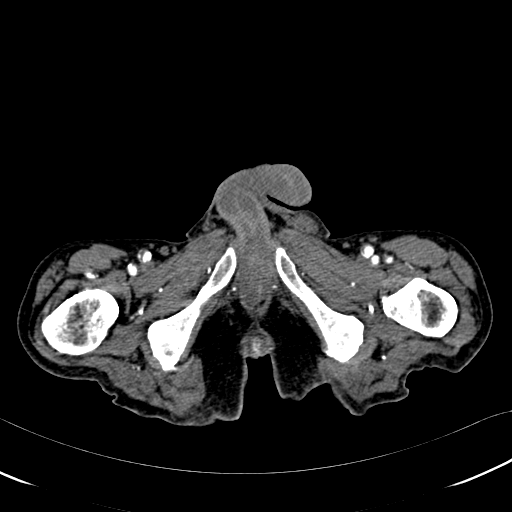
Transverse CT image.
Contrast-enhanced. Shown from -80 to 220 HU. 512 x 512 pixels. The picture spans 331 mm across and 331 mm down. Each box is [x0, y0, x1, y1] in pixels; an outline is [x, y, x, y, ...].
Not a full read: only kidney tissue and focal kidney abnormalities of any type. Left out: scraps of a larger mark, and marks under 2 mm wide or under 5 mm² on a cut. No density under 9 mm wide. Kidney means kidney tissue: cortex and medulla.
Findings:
No kidney is on this slice, which lies roughly 24 cm below the level of the kidneys.